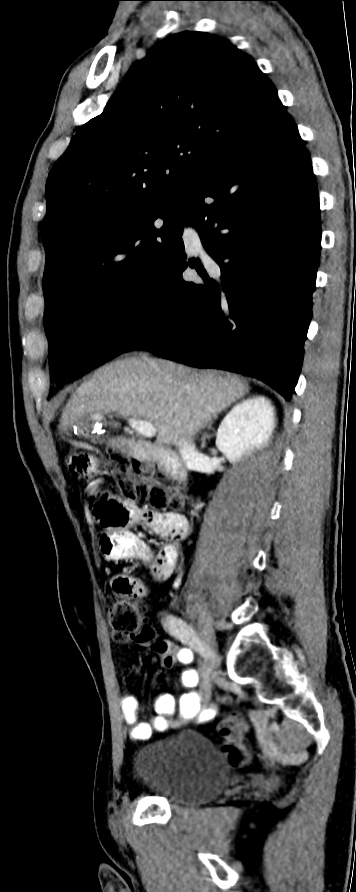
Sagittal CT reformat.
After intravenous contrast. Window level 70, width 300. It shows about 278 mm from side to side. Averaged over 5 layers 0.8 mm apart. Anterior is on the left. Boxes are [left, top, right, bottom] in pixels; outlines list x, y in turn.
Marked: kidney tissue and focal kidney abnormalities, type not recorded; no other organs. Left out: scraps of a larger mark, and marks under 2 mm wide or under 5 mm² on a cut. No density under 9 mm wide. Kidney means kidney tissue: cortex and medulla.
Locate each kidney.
Right kidney tissue: outline [255, 397, 265, 397, 270, 402, 271, 409, 274, 413, 273, 436, 265, 445, 255, 448, 249, 448, 243, 454, 241, 454, 236, 461, 233, 461, 232, 459, 226, 457, 216, 444, 218, 429, 222, 425, 222, 422, 228, 413, 242, 402].
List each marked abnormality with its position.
No focal abnormality is marked in the right kidney on this image.